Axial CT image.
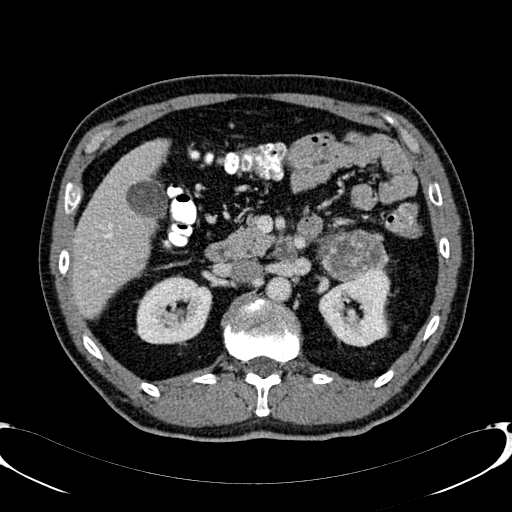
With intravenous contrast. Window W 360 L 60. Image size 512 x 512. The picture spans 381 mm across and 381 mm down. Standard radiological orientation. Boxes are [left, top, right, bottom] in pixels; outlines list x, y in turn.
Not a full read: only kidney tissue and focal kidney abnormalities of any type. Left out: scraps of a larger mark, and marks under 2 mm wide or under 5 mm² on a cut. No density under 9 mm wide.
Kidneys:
Right kidney tissue: [136, 276, 214, 346], cut through its upper pole. Left kidney tissue: outline [383, 268, 383, 273, 389, 281, 389, 289, 386, 295, 386, 304, 384, 309, 387, 331, 383, 336, 365, 347, 356, 347, 347, 344, 336, 336, 328, 323, 323, 318, 319, 309, 320, 301, 330, 290, 344, 284, 347, 280], at the level of its upper pole.
53 x 42 mm lesion of the left kidney, anterior part, outline [354, 230, 364, 231, 374, 235, 379, 234, 382, 237, 387, 257, 387, 264, 382, 269, 377, 269, 347, 281, 341, 281, 327, 274, 323, 269, 318, 256, 319, 241, 321, 238, 328, 235, 334, 235, 342, 232, 350, 232]; average density 60 HU, hypodense to the adjacent parenchyma (155 HU).
No focal abnormality is marked in the right kidney on this image.